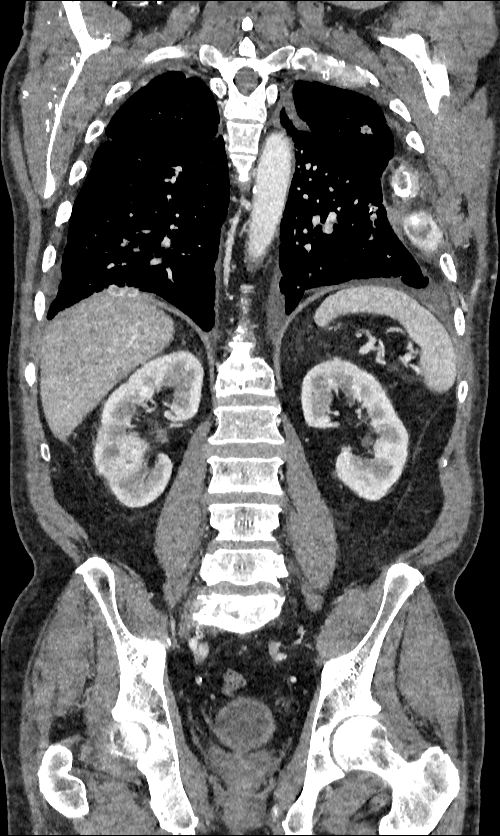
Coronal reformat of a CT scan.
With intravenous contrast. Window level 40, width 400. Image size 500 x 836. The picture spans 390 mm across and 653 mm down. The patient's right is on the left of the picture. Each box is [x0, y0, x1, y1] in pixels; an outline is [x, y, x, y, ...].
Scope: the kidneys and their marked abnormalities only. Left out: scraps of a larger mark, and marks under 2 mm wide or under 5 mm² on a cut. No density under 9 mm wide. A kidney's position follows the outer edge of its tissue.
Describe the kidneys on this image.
Right kidney [91, 348, 205, 510]. Left kidney tissue: [300, 357, 410, 503].
Focal lesion of the right kidney, at [126, 459, 134, 464]; seen only at its margin on this cut.
The left kidney shows no marked focal lesion here.